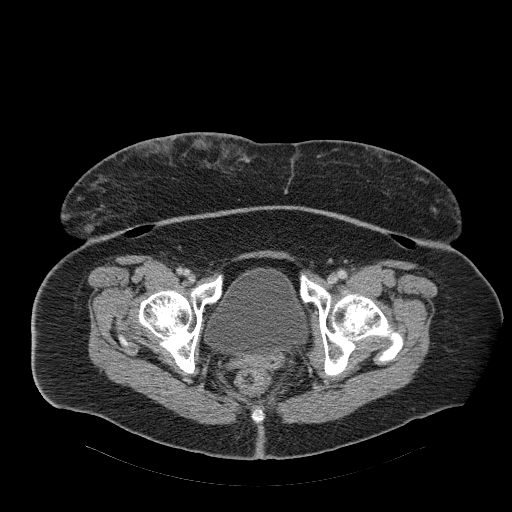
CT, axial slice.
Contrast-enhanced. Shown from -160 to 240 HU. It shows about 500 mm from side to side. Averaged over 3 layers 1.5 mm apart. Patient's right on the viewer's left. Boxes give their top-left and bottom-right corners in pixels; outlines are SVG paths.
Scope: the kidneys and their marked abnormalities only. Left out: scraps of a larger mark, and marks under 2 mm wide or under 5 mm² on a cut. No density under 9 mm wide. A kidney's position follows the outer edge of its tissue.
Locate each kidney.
This slice is roughly 22 cm below the level of the kidneys and shows no kidney.
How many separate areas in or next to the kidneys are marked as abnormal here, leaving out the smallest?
None.